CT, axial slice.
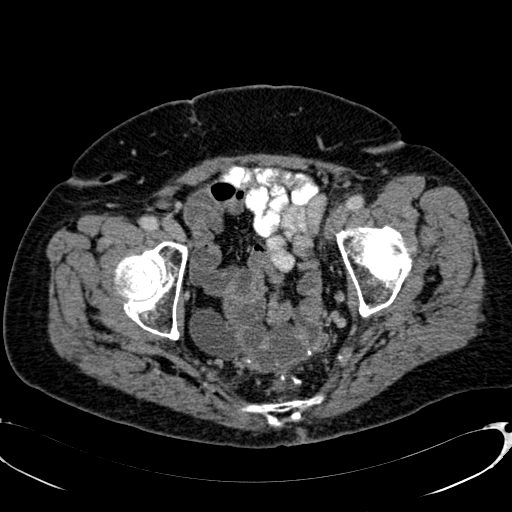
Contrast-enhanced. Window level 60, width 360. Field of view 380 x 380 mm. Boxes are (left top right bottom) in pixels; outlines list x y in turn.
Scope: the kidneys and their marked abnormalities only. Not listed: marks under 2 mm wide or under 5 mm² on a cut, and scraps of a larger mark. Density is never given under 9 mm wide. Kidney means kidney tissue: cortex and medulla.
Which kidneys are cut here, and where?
This slice is about 10 cm below the level of the kidneys and shows no kidney.
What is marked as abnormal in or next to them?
None.